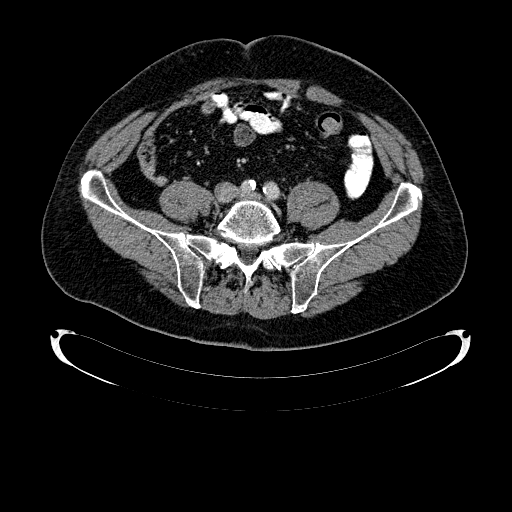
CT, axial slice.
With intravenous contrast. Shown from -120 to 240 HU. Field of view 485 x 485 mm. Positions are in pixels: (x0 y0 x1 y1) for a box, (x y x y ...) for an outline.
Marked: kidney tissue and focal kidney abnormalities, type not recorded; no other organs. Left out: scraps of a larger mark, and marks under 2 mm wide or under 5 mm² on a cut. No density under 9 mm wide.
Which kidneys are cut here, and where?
This slice is roughly 5 cm below the level of the kidneys and shows no kidney.
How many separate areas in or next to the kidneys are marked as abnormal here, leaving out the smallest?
None.